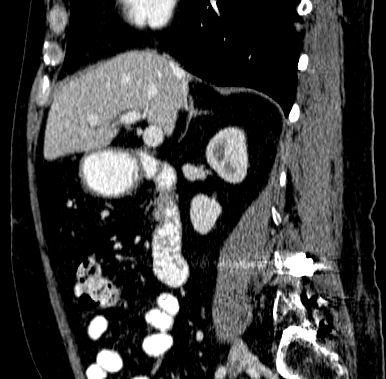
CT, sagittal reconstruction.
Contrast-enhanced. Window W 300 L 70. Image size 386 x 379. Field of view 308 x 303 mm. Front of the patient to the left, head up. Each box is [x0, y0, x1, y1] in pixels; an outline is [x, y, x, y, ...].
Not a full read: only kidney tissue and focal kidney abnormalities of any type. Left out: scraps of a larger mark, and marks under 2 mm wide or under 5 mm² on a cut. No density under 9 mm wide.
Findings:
Right kidney tissue: in two parts, outline [196, 195, 207, 195, 209, 197, 213, 197, 217, 201, 220, 207, 218, 218, 215, 221, 212, 229, 204, 235, 194, 229, 192, 219, 190, 217, 190, 207, 192, 205, 192, 201] and outline [224, 128, 239, 128, 242, 130, 244, 132, 245, 141, 247, 143, 247, 170, 245, 172, 243, 180, 238, 184, 229, 184, 225, 182, 210, 167, 207, 161, 207, 147, 210, 142, 210, 139].
The right kidney shows no marked focal lesion here.